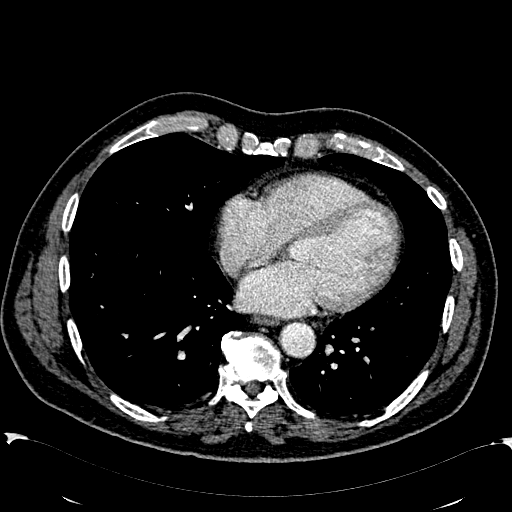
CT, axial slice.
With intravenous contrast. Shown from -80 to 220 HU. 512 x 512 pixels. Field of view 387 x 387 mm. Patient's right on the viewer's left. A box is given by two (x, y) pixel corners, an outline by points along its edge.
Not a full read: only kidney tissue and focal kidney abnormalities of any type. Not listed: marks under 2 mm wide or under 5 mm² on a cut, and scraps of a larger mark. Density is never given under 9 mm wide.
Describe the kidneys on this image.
No kidney is on this slice, which lies about 8 cm above the level of the kidneys.